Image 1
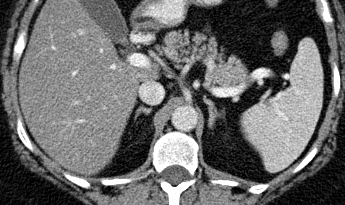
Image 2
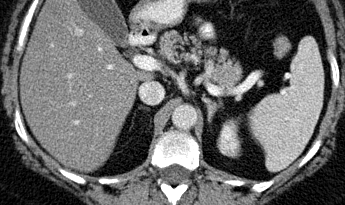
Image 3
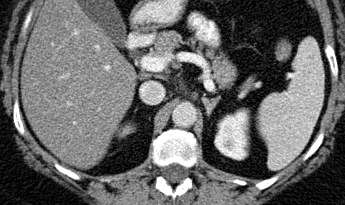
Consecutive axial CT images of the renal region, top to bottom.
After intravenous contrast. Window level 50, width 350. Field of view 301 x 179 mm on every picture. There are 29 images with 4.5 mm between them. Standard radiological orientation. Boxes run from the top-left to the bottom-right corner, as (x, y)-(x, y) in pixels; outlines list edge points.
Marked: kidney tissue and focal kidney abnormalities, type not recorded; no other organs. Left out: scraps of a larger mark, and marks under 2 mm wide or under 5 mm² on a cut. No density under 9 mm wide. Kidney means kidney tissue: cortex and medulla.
The left kidney comes into view on image 2. Right kidney: first seen on image 3. On image 2, left kidney (216, 118)-(242, 159). The left kidney shows a marked area that goes on past image 3.
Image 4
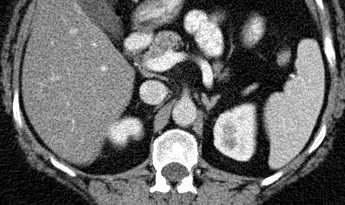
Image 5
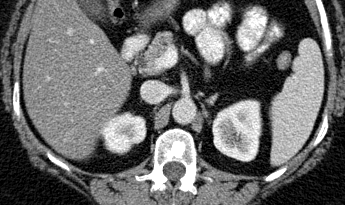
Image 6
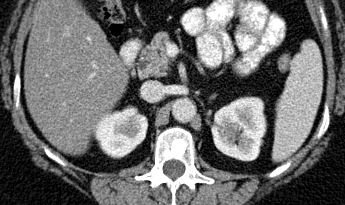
Image 6: right kidney (94, 105)-(150, 159) and left kidney (210, 95)-(268, 163). 1.2 x 1.1 cm abnormality of the left kidney, posteromedial upper third, on images 3 to 6, widest on image 4 at (222, 136)-(238, 150); average density 70 HU, darker than the nearby kidney tissue (about 165 HU).
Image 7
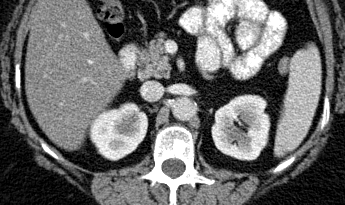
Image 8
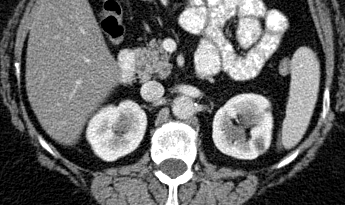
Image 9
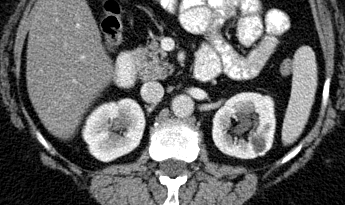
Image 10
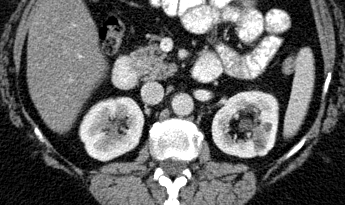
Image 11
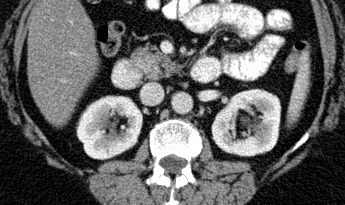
On image 11, right kidney (76, 95)-(144, 161) and left kidney (210, 87)-(283, 159). 1.7 x 1.5 cm abnormality of the left kidney, posterolateral part, at the junction of the middle third and upper third, on images 8 to 10, widest on image 9 at (249, 133)-(268, 154); average density 20 HU, hypodense to the adjacent parenchyma (145 HU). 0.9 x 0.8 cm abnormality of the left kidney, lateral part, at the junction of the middle third and upper third, seen from image 9 to 10; on image 10 it is at (263, 121)-(274, 133). 0.6 x 0.4 cm abnormality of the right kidney, posterior upper third, seen on image 11, (105, 148)-(111, 156). Another marked area on the left continues beyond image 11.
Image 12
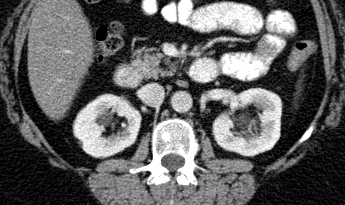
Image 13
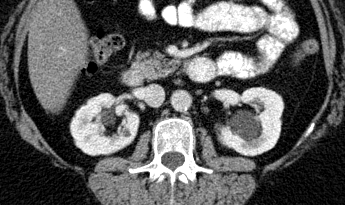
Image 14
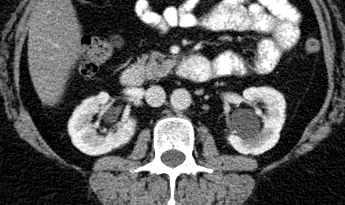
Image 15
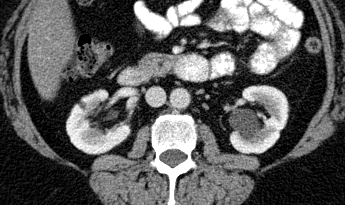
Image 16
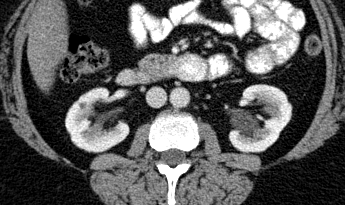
Image 15: right kidney (64, 88)-(133, 157) and left kidney outline (252, 86) (268, 86) (278, 89) (286, 96) (288, 102) (288, 119) (286, 125) (280, 132) (280, 137) (278, 141) (270, 149) (260, 154) (240, 152) (234, 148) (231, 143) (231, 140) (229, 139) (234, 131) (246, 137) (254, 136) (264, 127) (265, 120) (269, 119) (271, 116) (266, 108) (262, 104) (256, 102) (255, 100) (247, 100) (243, 97) (243, 90). Abnormality of the right kidney, medial part, at the junction of the middle third and upper third, 0.8 x 0.6 cm, seen from image 12 to 13; on image 13 it is at (122, 127)-(132, 138). 1.0 x 0.8 cm abnormality of the right kidney, anterior middle third, on images 15 to 16, widest on image 15 at (77, 99)-(88, 112). The left kidney shows a marked area that goes on past image 16.
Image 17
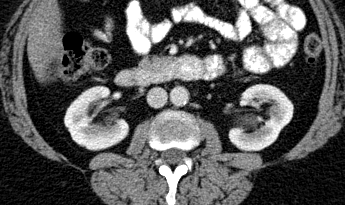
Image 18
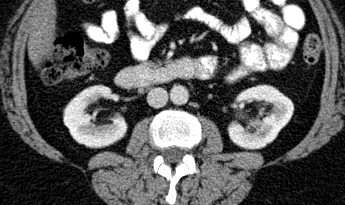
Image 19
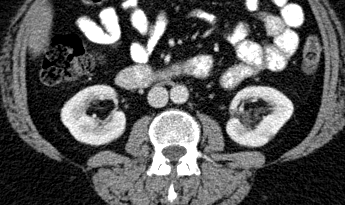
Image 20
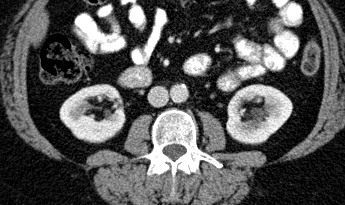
Image 20: right kidney (59, 82)-(126, 144) and left kidney (224, 82)-(295, 146). Area marked in the left renal sinus, seen from image 11 to 17; on image 15 it is at (230, 108)-(259, 136); lesion or part of the collecting system, not told apart; about 10 HU inside, close to water in density.
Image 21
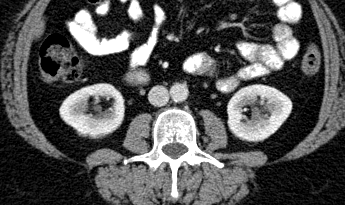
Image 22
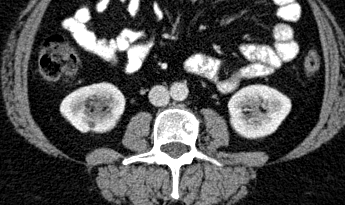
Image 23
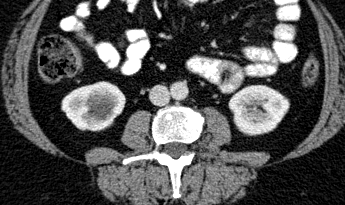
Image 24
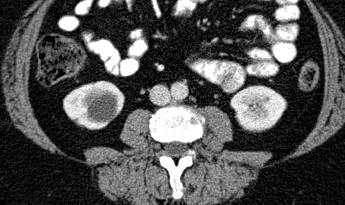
On image 22, right kidney (59, 81)-(127, 135) and left kidney (226, 83)-(293, 140). The right kidney has an abnormality of 0.8 x 0.6 cm, posterior lower third, on images 22 to 23, widest on image 22 at (86, 120)-(97, 129). A further marked area on the right goes on past image 24.
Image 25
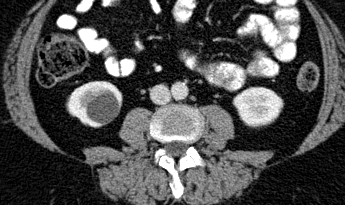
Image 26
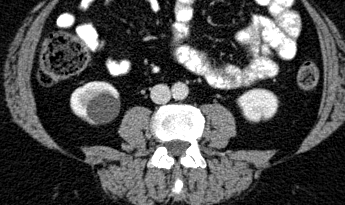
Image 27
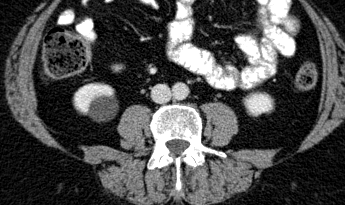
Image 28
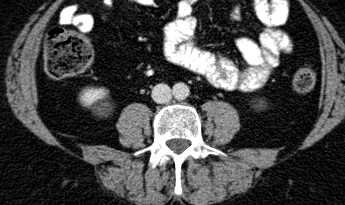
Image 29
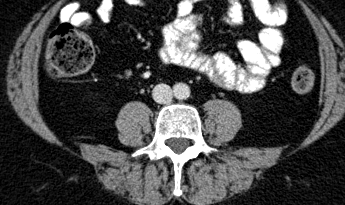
Image 25: right kidney outline (94, 81) (106, 81) (115, 87) (122, 97) (122, 105) (119, 106) (116, 96) (112, 92) (108, 90) (98, 97) (95, 97) (88, 104) (87, 116) (93, 121) (101, 124) (100, 127) (88, 125) (73, 116) (67, 105) (68, 98) (75, 90) (85, 86) (89, 82) and left kidney (232, 85)-(285, 129). 3.0 x 2.8 cm abnormality of the right kidney, posteromedial lower third, on images 23 to 28, widest on image 26 at (86, 89)-(121, 125); average density 10 HU, close to water in density. The left kidney ends on image 27. The right kidney ends on image 28.
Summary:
The right kidney measures about 12.5 cm from pole to pole (tissue volume about 160 mL), with five marked areas seen on these images.
The left kidney measures about 13 cm from pole to pole (tissue volume about 180 mL), with four marked areas.